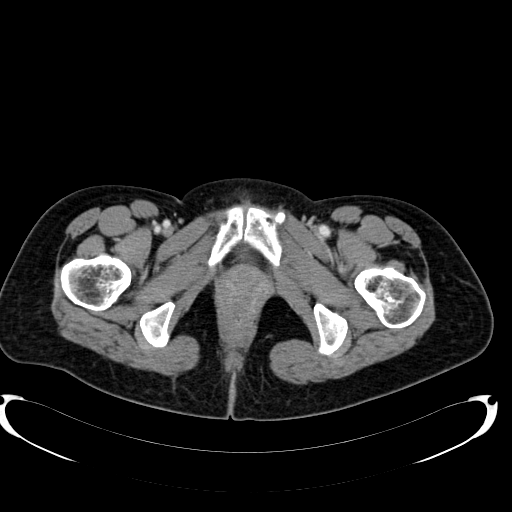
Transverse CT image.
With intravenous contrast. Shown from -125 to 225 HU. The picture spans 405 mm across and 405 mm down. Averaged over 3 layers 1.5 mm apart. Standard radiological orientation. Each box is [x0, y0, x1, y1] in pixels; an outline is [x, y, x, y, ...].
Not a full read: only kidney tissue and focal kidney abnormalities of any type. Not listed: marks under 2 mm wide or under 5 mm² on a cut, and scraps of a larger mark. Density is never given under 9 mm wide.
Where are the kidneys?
No kidney is on this slice, which lies roughly 21 cm below the level of the kidney.
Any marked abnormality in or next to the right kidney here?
No.
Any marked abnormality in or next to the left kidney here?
No.